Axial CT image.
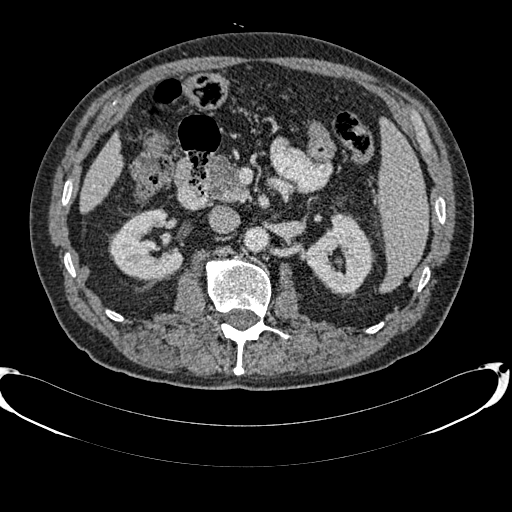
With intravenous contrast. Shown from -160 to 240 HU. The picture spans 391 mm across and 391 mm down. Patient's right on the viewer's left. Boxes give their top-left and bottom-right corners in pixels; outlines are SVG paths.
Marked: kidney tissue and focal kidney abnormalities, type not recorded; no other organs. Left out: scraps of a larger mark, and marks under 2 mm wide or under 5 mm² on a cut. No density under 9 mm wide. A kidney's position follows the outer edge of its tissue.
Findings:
Right kidney tissue: outline M152 210L164 211L166 213V219L164 223L154 225L151 230H149L141 237V240L152 242V249L149 252L154 258L159 259L162 255L166 253H172L173 250H177L180 254H182V263L178 270H176L173 274L167 275L164 278L156 280L140 279L134 275L126 274L115 262L110 249L111 242L113 241L115 234L122 228L127 221H129L132 217L139 215L140 213Z, at the level of its mid portion. Left kidney tissue: outline M334 213H343L344 215L351 216L356 221L360 228L363 230L365 236L367 237L372 251L371 270L365 277L363 283L357 289V291L354 293H348L347 295H342L341 293L335 292L332 288H330L313 271V269L308 265L306 261V253L308 252L310 247L316 244L333 227V225L331 224V216Z.
No focal abnormality is marked in either kidney on this image.